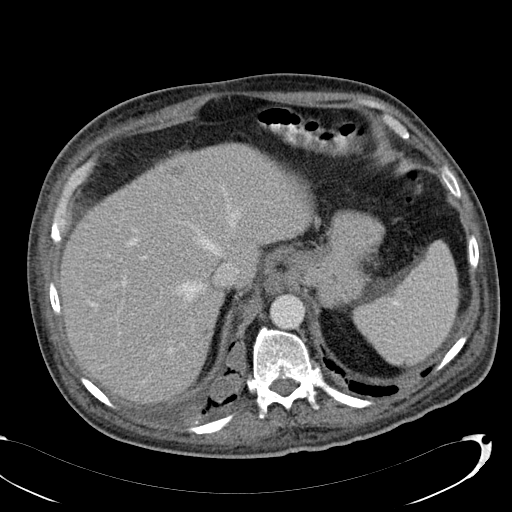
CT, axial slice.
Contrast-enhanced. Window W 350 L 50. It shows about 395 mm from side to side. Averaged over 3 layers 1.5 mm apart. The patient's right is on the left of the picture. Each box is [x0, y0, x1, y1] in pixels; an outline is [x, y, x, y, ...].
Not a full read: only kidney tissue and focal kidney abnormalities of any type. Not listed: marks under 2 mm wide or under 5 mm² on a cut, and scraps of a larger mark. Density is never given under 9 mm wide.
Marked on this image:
This slice is less than 3 cm above the level of the kidneys and shows no kidney.